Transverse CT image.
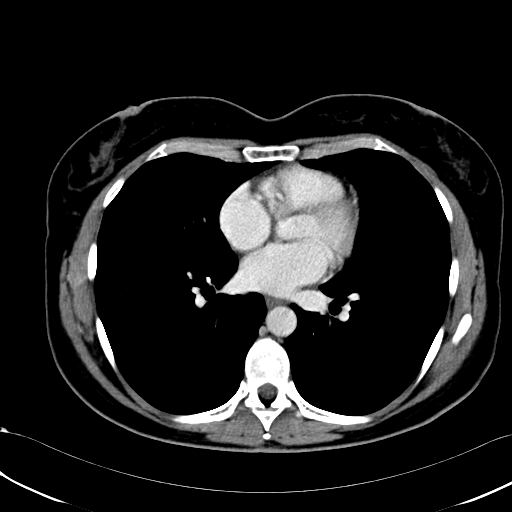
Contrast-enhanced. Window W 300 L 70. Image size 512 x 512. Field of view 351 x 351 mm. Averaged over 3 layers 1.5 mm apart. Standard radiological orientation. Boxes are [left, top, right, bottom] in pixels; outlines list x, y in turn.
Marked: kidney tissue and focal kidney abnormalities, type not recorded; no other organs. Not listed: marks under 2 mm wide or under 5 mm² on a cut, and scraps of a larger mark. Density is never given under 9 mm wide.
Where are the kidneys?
No kidney is on this slice, which lies about 9 cm above the level of the kidneys.
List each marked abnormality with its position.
None.